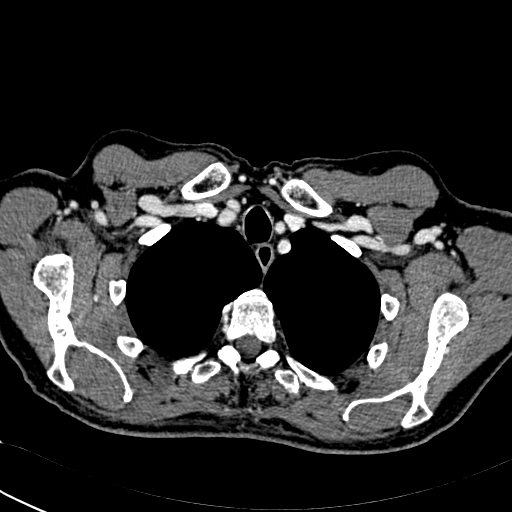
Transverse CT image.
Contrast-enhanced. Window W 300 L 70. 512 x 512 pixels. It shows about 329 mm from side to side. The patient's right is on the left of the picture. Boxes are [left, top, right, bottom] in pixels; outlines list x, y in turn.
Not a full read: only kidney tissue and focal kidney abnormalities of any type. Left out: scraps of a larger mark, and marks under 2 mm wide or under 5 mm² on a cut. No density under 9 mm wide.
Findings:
The slice lies above the level of the kidney, by about 24 cm; no kidney tissue is cut.